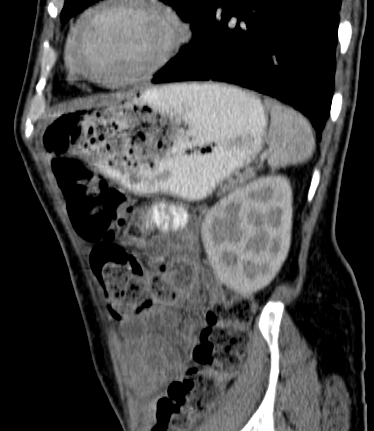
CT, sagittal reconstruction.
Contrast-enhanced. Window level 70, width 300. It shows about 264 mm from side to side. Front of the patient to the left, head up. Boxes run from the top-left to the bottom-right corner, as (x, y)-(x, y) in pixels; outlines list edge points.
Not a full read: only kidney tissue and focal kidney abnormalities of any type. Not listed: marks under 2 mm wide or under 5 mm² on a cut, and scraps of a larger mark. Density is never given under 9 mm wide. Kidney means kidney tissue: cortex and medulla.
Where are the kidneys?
Left kidney tissue: outline (274, 174) (285, 176) (289, 180) (292, 189) (291, 204) (293, 207) (293, 217) (291, 227) (290, 250) (287, 258) (273, 278) (272, 282) (251, 295) (239, 295) (233, 292) (212, 271) (205, 260) (205, 245) (202, 237) (202, 222) (214, 204) (220, 199) (258, 178).
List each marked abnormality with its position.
None to list on this cut.